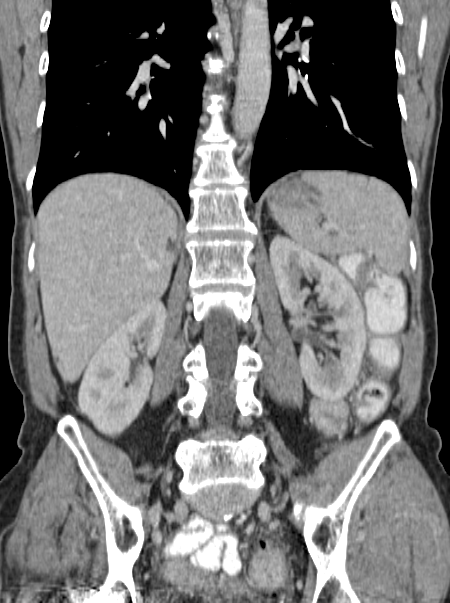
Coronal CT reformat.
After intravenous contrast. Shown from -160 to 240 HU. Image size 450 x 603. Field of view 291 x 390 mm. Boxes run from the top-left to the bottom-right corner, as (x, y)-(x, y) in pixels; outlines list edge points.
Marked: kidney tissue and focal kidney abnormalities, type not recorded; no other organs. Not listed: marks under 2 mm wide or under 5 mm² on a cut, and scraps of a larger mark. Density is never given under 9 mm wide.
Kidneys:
Right kidney (76, 297)-(167, 436). The left renal parenchyma is at (268, 235)-(368, 403).
No focal abnormality is marked in either kidney on this image.